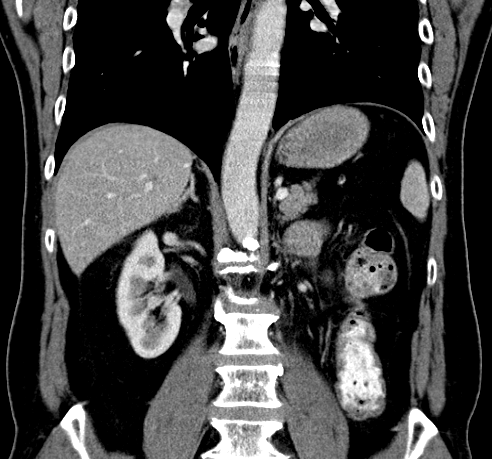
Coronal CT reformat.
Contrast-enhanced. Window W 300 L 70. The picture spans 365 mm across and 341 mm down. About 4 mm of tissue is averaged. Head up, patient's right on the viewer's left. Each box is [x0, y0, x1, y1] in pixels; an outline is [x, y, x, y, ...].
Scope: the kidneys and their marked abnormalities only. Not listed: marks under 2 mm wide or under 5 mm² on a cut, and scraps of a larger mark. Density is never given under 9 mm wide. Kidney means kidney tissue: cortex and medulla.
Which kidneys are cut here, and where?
Right kidney tissue: outline [150, 232, 154, 234, 157, 245, 162, 252, 165, 267, 163, 271, 167, 275, 167, 278, 164, 282, 161, 283, 151, 283, 143, 292, 143, 297, 145, 299, 146, 305, 149, 308, 149, 315, 152, 320, 159, 323, 163, 323, 165, 321, 164, 313, 166, 298, 170, 302, 173, 304, 175, 303, 179, 306, 181, 310, 181, 324, 174, 340, 163, 353, 155, 358, 144, 358, 137, 354, 127, 329, 121, 322, 117, 297, 120, 286, 120, 276, 126, 266, 128, 257, 136, 247, 137, 242]. No left kidney on this image.
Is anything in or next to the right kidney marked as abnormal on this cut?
No. No abnormality is recorded in the right kidney on this cut.
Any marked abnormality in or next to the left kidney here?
No.